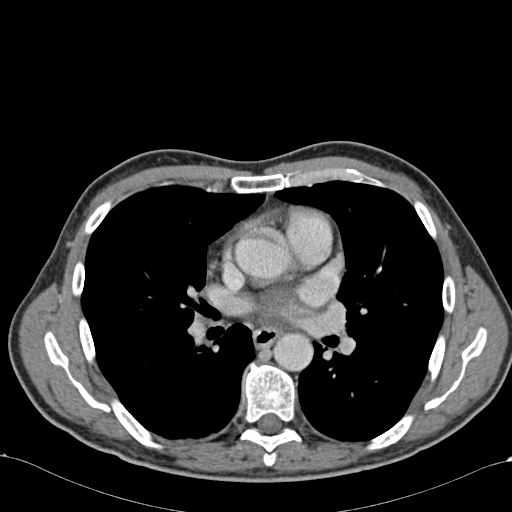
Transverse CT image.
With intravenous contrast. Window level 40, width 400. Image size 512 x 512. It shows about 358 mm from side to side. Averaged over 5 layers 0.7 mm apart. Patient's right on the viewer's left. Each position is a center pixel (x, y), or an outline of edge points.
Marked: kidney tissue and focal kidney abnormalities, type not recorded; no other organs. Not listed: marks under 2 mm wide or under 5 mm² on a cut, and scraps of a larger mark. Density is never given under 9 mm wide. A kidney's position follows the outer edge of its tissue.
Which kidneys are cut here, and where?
This slice is about 14 cm above the level of the kidney and shows no kidney.
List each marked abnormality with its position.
None.